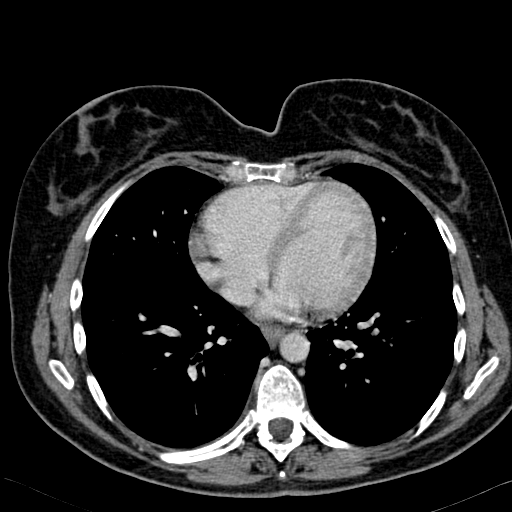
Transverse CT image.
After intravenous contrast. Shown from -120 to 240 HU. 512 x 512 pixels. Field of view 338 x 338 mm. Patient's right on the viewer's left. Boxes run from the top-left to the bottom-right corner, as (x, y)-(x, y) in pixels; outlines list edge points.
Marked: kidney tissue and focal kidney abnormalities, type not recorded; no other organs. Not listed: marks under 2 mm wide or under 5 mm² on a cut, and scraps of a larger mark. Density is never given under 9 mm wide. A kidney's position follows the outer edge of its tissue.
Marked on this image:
The slice lies above the level of the kidneys, by roughly 7 cm; no kidney tissue is cut.